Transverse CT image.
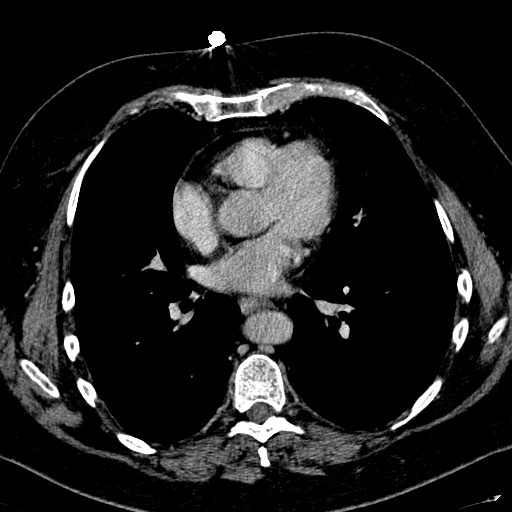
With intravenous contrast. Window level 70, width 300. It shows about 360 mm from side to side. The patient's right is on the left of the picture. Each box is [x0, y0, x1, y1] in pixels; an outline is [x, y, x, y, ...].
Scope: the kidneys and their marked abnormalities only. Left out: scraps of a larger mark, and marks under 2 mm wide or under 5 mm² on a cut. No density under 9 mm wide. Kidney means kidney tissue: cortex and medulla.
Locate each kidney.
No kidney is on this slice, which lies roughly 12 cm above the level of the kidneys.
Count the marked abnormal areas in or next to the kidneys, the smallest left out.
None.